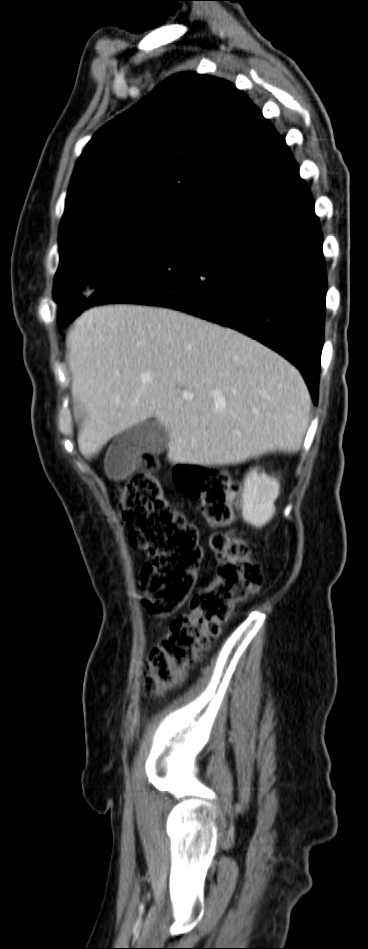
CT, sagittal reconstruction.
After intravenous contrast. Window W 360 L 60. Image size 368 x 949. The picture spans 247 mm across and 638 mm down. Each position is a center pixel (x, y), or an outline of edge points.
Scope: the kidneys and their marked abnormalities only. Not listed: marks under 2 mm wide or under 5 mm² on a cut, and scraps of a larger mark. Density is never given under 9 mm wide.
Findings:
Right kidney tissue: outline (255, 470) (260, 475) (267, 473) (273, 476) (278, 484) (273, 515) (270, 520) (261, 527) (251, 526) (245, 520) (243, 514) (242, 488) (248, 474).
Right renal focal abnormality, at center (260, 472); under 5 mm on this cut.